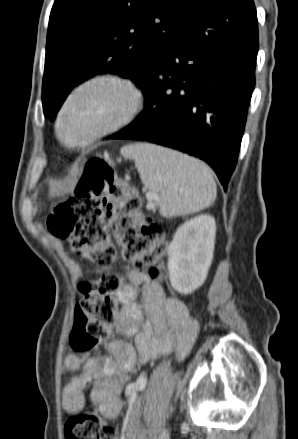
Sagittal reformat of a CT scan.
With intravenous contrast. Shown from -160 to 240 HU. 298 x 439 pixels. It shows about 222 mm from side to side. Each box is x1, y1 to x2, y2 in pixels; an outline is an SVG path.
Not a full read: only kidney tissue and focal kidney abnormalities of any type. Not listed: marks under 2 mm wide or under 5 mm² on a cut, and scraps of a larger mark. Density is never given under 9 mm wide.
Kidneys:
Left kidney x1=165 y1=214 x2=218 y2=296.
The left kidney shows no marked focal lesion here.